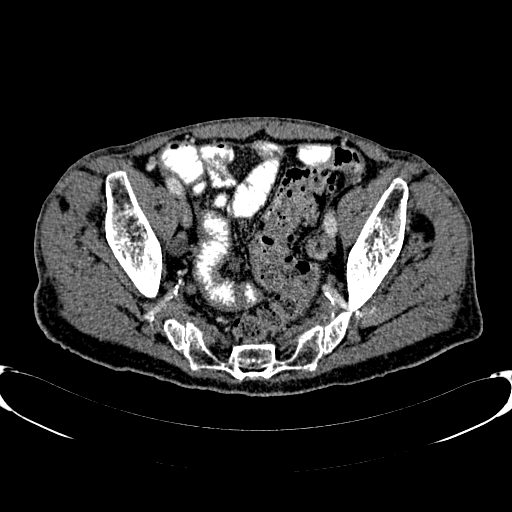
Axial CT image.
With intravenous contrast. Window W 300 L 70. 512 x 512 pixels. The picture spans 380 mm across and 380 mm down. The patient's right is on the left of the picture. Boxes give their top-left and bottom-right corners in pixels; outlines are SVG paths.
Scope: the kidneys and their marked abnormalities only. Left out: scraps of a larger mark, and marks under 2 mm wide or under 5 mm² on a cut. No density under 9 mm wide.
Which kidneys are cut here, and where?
The slice lies below the level of the kidneys, by roughly 15 cm; no kidney tissue is cut.
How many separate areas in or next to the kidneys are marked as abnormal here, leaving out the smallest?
None.